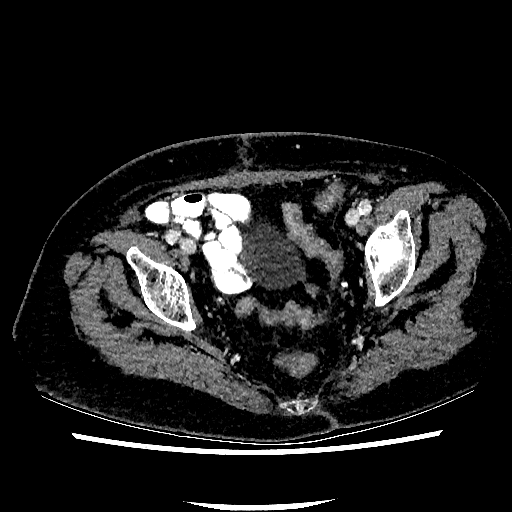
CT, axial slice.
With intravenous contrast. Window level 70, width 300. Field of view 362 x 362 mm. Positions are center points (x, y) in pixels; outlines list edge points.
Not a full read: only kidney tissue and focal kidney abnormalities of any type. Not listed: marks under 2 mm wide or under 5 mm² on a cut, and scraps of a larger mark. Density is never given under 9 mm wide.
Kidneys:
No kidney is on this slice, which lies roughly 13 cm below the level of the kidneys.